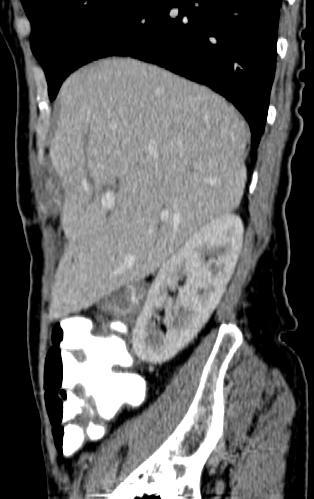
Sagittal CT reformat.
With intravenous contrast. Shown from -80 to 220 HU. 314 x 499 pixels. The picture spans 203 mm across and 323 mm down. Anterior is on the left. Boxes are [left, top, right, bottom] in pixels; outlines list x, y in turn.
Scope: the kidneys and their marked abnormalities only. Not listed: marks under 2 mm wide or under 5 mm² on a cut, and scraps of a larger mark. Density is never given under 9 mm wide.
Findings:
Right kidney [129, 214, 244, 366].